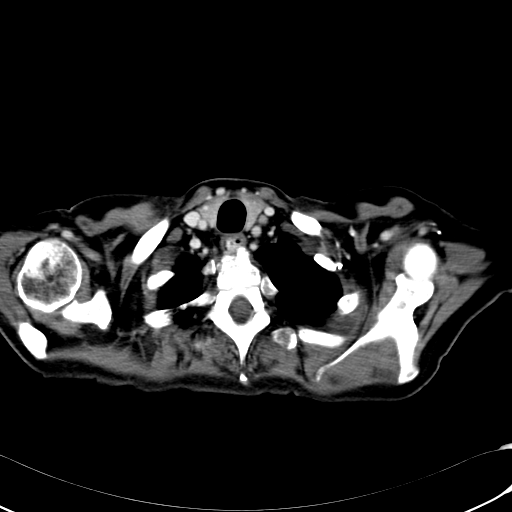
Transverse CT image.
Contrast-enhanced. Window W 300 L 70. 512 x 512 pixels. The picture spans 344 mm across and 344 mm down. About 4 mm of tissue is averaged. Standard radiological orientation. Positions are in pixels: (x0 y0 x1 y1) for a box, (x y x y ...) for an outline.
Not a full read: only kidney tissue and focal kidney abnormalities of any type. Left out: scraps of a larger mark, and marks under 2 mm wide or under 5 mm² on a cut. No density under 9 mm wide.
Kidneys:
This slice is roughly 23 cm above the level of the kidneys and shows no kidney.